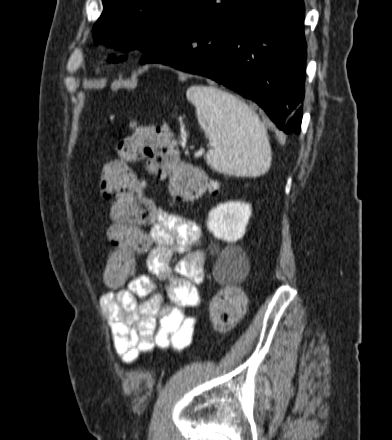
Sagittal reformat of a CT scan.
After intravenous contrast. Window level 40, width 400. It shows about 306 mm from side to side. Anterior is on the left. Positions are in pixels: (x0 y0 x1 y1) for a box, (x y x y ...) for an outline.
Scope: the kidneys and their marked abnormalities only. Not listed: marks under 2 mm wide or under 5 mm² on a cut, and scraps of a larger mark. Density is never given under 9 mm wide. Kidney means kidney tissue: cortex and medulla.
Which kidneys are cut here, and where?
Left kidney tissue: outline (229 202 247 204 251 209 251 215 249 222 247 224 247 228 243 236 238 241 241 247 239 248 235 244 231 242 226 250 219 253 222 242 213 236 209 228 209 215 215 207 217 207 220 204 226 204).
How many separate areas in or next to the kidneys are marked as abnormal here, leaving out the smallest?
One.
Focal lesion of the left kidney, lower pole, 34 x 26 mm, outline (229 242 234 242 242 248 242 250 247 256 246 259 249 268 248 274 245 280 242 282 242 284 233 284 231 282 226 282 224 284 220 284 216 282 216 279 213 274 215 265 221 252 227 247); mean about 10 HU, close to water in density.